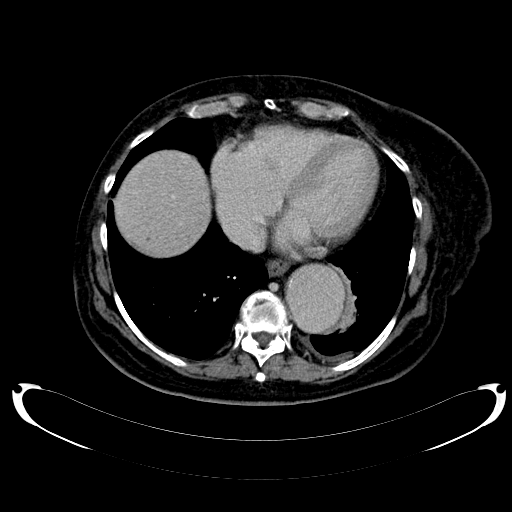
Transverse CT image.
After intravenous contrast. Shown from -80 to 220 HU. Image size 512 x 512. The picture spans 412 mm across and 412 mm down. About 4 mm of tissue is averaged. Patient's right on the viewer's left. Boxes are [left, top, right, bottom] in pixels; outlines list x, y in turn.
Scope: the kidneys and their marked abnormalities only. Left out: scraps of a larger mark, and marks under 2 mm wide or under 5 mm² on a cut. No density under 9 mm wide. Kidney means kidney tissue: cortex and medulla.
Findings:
The slice lies above the level of the kidneys, by roughly 7 cm; no kidney tissue is cut.